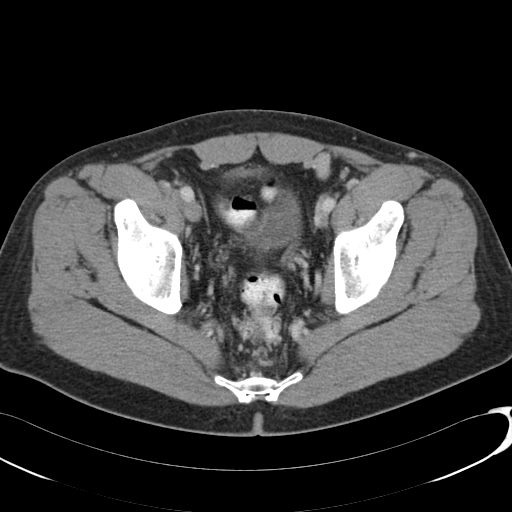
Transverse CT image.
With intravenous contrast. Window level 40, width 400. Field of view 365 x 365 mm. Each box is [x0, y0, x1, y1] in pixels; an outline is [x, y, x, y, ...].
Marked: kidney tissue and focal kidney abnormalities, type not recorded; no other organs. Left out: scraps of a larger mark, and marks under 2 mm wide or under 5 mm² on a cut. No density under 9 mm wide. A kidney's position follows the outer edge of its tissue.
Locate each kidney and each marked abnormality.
This slice is about 16 cm below the level of the kidneys and shows no kidney.